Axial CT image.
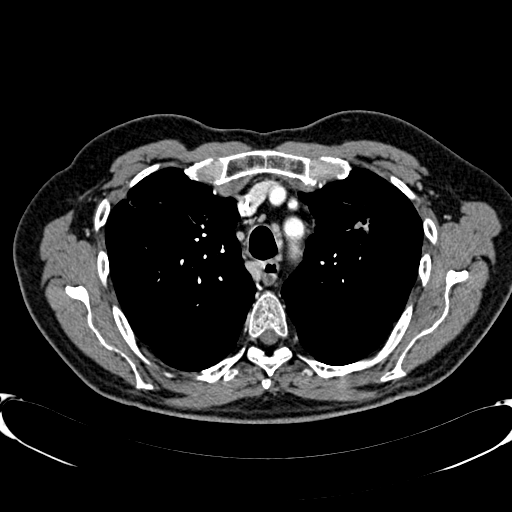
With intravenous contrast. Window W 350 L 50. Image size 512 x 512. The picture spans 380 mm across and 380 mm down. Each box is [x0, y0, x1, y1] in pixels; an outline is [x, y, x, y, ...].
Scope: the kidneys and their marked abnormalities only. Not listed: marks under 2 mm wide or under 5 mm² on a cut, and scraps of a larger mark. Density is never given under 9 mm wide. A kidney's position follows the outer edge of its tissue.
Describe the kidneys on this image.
The slice lies above the level of the kidneys, by roughly 24 cm; no kidney tissue is cut.